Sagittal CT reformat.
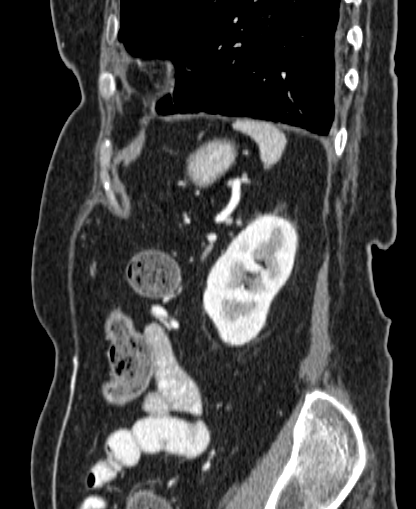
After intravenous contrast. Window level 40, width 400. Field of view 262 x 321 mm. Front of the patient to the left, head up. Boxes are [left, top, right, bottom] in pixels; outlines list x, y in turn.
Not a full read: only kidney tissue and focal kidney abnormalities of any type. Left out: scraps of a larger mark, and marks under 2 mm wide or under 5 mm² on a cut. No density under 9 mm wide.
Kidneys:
Left kidney [202, 214, 298, 347].
No focal abnormality is recorded in the left kidney on this cut.